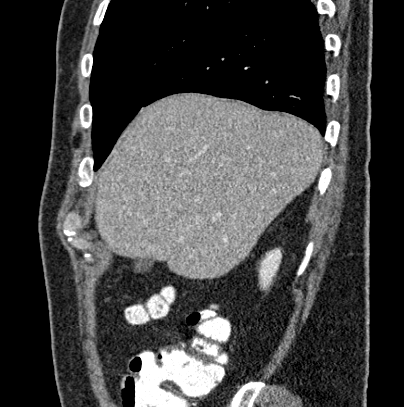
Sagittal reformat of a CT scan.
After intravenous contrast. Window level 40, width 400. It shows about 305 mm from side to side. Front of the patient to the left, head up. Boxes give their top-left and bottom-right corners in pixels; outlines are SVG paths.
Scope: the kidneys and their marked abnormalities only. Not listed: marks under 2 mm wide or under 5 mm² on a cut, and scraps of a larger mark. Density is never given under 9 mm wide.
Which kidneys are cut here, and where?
The right renal parenchyma is at x1=256 y1=246 x2=284 y2=290.
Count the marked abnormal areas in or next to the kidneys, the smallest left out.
None.
No focal abnormality is marked in the right kidney on this image.